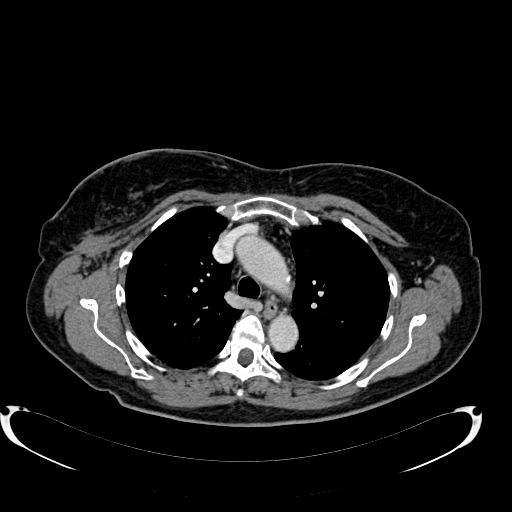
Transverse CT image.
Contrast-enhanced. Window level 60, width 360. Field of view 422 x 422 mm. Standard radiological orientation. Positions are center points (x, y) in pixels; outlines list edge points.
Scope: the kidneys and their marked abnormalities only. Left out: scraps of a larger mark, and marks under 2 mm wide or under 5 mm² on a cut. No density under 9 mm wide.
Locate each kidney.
The slice lies above the level of the kidneys, by roughly 16 cm; no kidney tissue is cut.
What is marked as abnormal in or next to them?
None.